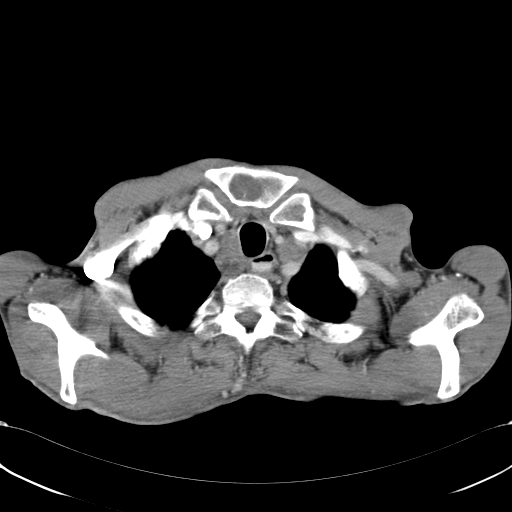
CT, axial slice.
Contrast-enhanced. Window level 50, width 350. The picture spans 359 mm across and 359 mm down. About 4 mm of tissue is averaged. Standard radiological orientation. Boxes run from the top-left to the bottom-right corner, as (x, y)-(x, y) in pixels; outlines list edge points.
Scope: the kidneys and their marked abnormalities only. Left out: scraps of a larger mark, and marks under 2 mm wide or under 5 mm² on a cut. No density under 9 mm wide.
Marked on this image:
This slice is roughly 29 cm above the level of the kidney and shows no kidney.